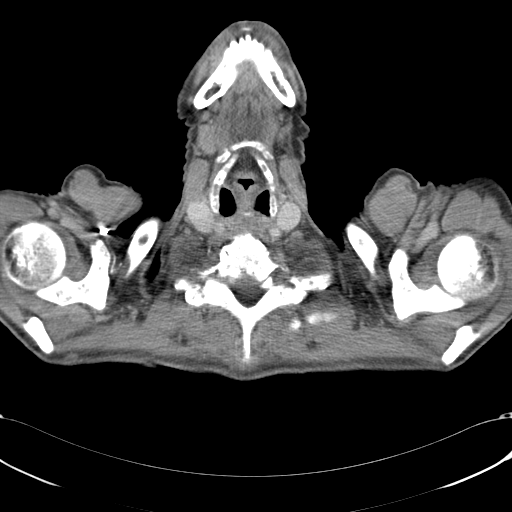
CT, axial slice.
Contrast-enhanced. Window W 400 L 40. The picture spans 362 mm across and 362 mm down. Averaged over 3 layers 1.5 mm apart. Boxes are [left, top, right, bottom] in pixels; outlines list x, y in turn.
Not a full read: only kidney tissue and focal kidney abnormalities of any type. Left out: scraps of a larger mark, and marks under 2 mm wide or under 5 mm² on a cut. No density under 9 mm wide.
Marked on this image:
No kidney is on this slice, which lies roughly 30 cm above the level of the kidneys.